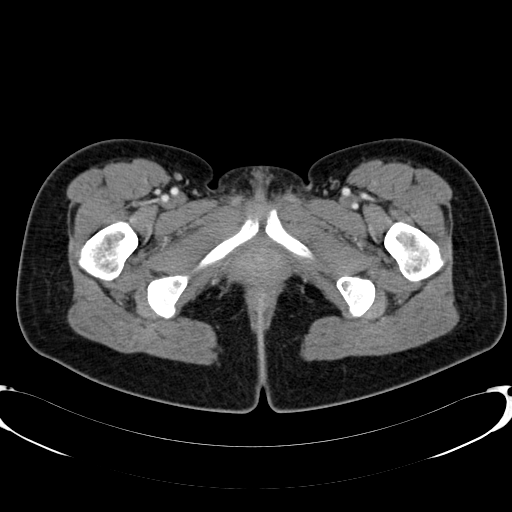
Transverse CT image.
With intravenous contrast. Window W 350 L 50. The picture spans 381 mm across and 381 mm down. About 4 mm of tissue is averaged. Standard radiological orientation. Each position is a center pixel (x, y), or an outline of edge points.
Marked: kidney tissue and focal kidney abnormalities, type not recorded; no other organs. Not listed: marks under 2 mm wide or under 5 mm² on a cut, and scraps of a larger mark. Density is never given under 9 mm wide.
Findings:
This slice is about 20 cm below the level of the kidneys and shows no kidney.